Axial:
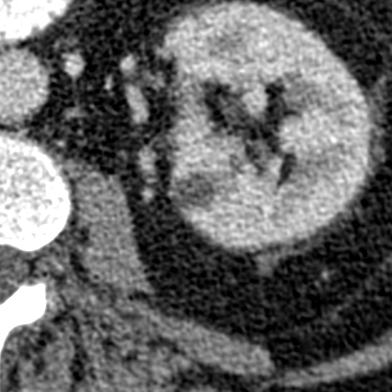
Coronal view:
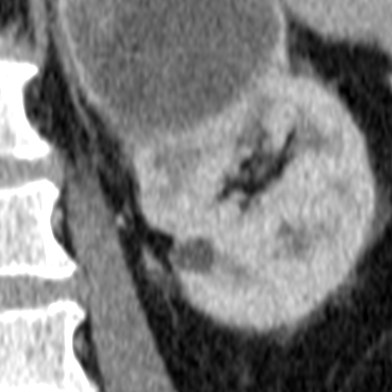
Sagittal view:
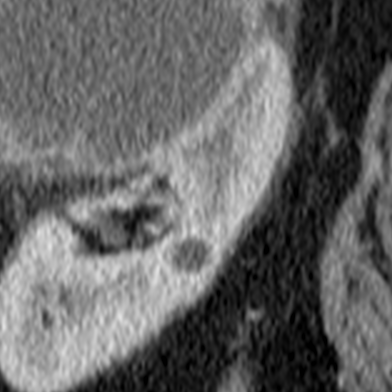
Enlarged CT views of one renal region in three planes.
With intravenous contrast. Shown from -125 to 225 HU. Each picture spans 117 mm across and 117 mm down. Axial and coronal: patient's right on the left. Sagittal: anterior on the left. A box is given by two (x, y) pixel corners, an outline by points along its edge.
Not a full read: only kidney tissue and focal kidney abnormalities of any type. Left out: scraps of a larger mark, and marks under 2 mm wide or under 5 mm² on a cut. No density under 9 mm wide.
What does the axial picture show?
Left kidney tissue: outline (230, 2) (271, 7) (274, 12) (291, 17) (294, 22) (306, 27) (319, 42) (324, 42) (327, 50) (339, 62) (349, 67) (350, 73) (362, 88) (365, 96) (365, 113) (370, 116) (370, 178) (365, 181) (362, 192) (355, 196) (355, 201) (350, 208) (341, 217) (329, 222) (325, 229) (314, 232) (311, 237) (303, 240) (289, 240) (287, 242) (269, 242) (266, 247) (259, 247) (256, 250) (236, 250) (232, 247) (220, 247) (217, 242) (205, 237) (180, 212) (180, 207) (183, 205) (189, 207) (205, 207) (208, 205) (214, 196) (215, 188) (210, 180) (203, 175) (191, 175) (175, 182) (175, 145) (189, 143) (181, 140) (170, 139) (170, 133) (175, 128) (175, 115) (177, 113) (177, 104) (175, 102) (177, 66) (174, 56) (170, 54) (167, 46) (167, 33) (181, 17) (190, 12) (195, 12) (198, 7) (225, 5).
- 14 by 10 mm focal lesion of the left kidney, posteromedial part, at (168, 173)-(217, 209); mean about 5 HU, near water density, darker than the nearby kidney tissue (about 115 HU).
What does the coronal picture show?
Left kidney tissue: outline (265, 73) (289, 74) (298, 78) (304, 78) (328, 90) (342, 103) (360, 130) (365, 151) (370, 161) (370, 172) (374, 185) (374, 213) (369, 243) (348, 282) (336, 294) (329, 297) (313, 315) (302, 324) (292, 328) (240, 330) (219, 323) (204, 313) (183, 292) (179, 282) (179, 271) (191, 270) (199, 275) (205, 274) (214, 259) (211, 244) (207, 240) (196, 239) (178, 247) (171, 236) (162, 233) (148, 221) (140, 207) (139, 186) (131, 166) (131, 160) (134, 150) (139, 143) (147, 141) (156, 135) (179, 132) (206, 121) (233, 104) (253, 85) (260, 75).
- Mass next to the left kidney, outline (60, 0) (276, 0) (276, 5) (272, 41) (267, 62) (257, 82) (247, 93) (236, 103) (196, 127) (181, 132) (156, 135) (144, 140) (137, 146) (130, 147) (125, 143) (105, 112) (80, 81); partly outside the picture; more likely arising from the adrenal gland than from the kidney.
- Focal lesion of the left kidney, medial part, 13 by 11 mm, at (169, 237)-(217, 277).
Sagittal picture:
Left kidney tissue: outline (265, 40) (282, 44) (283, 50) (289, 55) (292, 88) (289, 125) (267, 192) (251, 216) (237, 243) (225, 257) (218, 273) (192, 304) (177, 312) (155, 334) (148, 337) (129, 355) (89, 377) (82, 384) (67, 391) (16, 391) (8, 384) (0, 369) (0, 282) (7, 265) (29, 228) (43, 216) (54, 214) (60, 217) (72, 230) (79, 247) (86, 254) (144, 255) (149, 253) (154, 248) (155, 241) (170, 227) (175, 211) (169, 178) (153, 167) (153, 155) (165, 148) (200, 120) (224, 85) (234, 75) (235, 69) (240, 65) (240, 57) (243, 50) (258, 47) (cut off by the picture's edge).
Mass next to the left kidney, outline (0, 0) (276, 0) (261, 10) (229, 81) (198, 123) (166, 148) (151, 154) (126, 179) (81, 179) (67, 182) (11, 179) (3, 177) (0, 173); cut off by the picture's edge; more likely arising from the adrenal gland than from the kidney.
The left kidney has a focal lesion of 12 by 10 mm, posterior part, at (172, 237)-(214, 275).
The focal lesion at (168, 173)-(217, 209) (axial), (169, 237)-(217, 277) (coronal) and (172, 237)-(214, 275) (sagittal) is one and the same: left kidney, 13 x 11 x 11 mm (transverse x AP x craniocaudal).